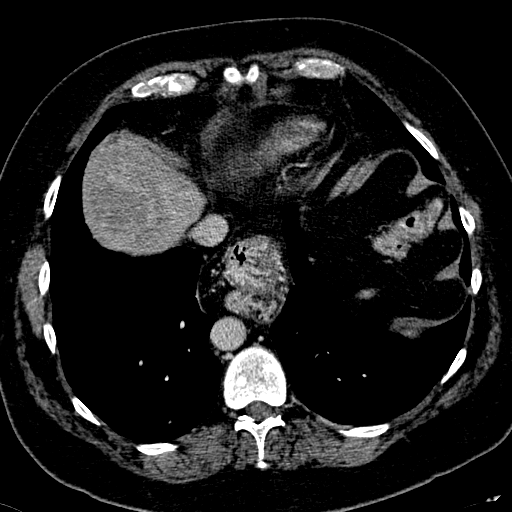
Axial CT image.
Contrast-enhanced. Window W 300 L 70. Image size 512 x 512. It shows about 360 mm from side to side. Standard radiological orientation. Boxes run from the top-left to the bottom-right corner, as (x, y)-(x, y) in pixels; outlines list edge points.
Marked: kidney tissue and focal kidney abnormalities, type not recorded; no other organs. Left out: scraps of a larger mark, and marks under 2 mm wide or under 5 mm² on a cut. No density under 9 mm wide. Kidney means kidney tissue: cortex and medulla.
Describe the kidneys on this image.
The slice lies above the level of the kidneys, by about 6 cm; no kidney tissue is cut.